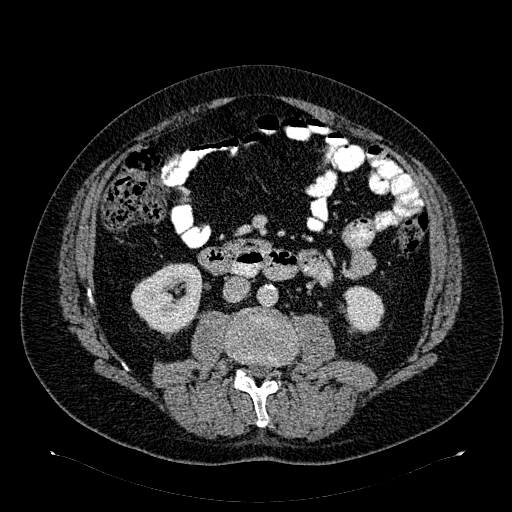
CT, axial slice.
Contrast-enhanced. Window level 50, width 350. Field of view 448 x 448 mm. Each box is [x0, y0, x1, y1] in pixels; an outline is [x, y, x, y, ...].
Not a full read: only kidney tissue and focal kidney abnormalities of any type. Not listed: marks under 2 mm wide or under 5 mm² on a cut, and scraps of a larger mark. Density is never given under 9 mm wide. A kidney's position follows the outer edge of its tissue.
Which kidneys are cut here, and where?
Right kidney tissue: [130, 262, 204, 334]. Left kidney tissue: [344, 285, 384, 332], at the level of its lower third.
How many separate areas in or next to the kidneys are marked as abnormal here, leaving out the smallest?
None to list on this cut.
No focal abnormality is marked in the left kidney on this image.